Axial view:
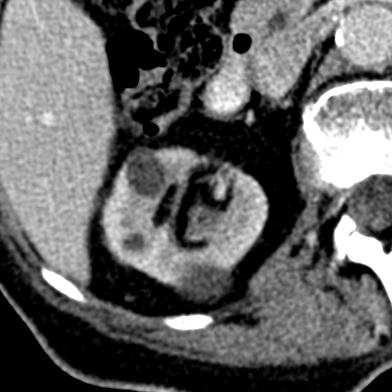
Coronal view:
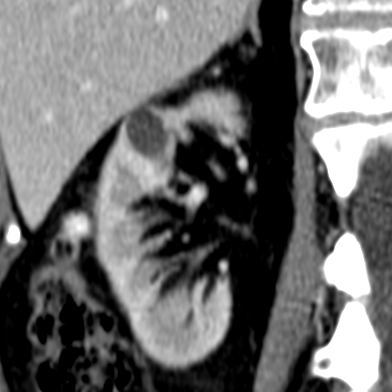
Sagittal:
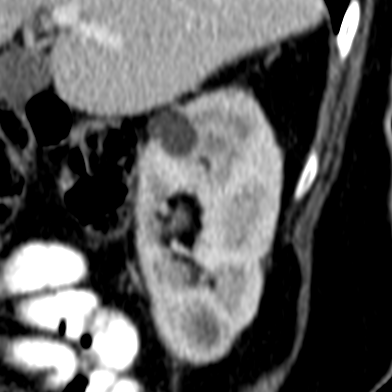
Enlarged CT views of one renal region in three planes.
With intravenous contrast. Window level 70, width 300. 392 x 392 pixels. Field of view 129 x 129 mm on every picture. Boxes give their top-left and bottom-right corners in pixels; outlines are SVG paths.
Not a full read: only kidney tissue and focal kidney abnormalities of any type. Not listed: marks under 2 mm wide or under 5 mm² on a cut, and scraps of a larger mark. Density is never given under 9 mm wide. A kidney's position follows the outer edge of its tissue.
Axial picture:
Right kidney tissue: in two parts, outline M123 169H126L128 174L130 186L138 194L150 196L152 198L159 197L157 204V221L159 223H165V225L169 227L171 241L179 249L187 252H202L212 244V230L216 219L228 208L229 203L232 201L231 194L233 192L235 178L243 172L251 174L253 176V182L259 186L260 191L263 192L268 201V216L261 228L259 239L255 241L251 247L245 251V255L235 263L230 274L215 268H209L207 264L195 266L180 283L179 291L167 284H161L145 274L137 272L129 266L127 262H123L120 257L110 249L108 235L104 233V215L108 213V203L110 197L114 195V184L118 178V174Z and outline M162 149H183L185 151H193L198 156V163L189 172L181 176L171 184L166 185L165 177L167 174V171L155 157V152L160 151Z.
The right kidney has a focal lesion of 7 x 6 mm, lateral part, at x1=122 y1=231 x2=147 y2=251.
Focal lesion of the right kidney, anterolateral part, 17 x 13 mm, outline M137 149H154L155 156L167 170L165 184L155 198L137 194L128 183L126 164L129 157Z; mean about 10 HU, close to water in density.
The right kidney has a focal lesion of 18 x 13 mm, posterior part, outline M204 264H208L210 268H216L226 272L233 279V289L219 301H193L185 297L180 292V282L188 274V272L194 266H202Z; mean about 15 HU, close to water in density.
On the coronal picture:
Right kidney tissue: outline M207 94H223L228 96L234 102L237 113L242 117L245 130L223 129L217 125L187 126L185 132L174 141L172 168L158 189L148 196L141 215V220L148 250L157 263L163 280L161 292L163 294H167L177 289H204L210 291L214 286L228 280L231 282L230 311L220 341L214 350L193 363L169 364L158 359L143 347L130 317L115 293L107 268L100 256L97 192L103 167L109 158L110 149L119 137L121 127H126L134 146L146 156L153 157L162 155L167 140L166 131L154 109L159 107H184L198 97Z.
- Focal lesion of the right kidney, lateral part, 17 x 12 mm, outline M134 111H152L163 122L167 135L163 155L148 157L139 152L133 146L127 133L126 122L130 113Z.
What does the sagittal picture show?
Right kidney tissue: outline M230 85L244 88L254 97L269 126L274 131V141L283 167L278 222L269 256L262 260V287L256 309L257 316L230 347L219 356L208 361H191L172 349L165 341L153 315L151 297L145 281L137 238L136 214L139 172L144 157V148L150 139L158 140L170 155L181 157L187 156L190 149L196 145V130L193 123L179 111L178 107L203 93Z.
- 18 x 14 mm focal lesion of the right kidney, anterior part, outline M158 111H180L193 122L196 129V146L190 150L188 156L180 157L169 155L162 145L150 136L148 126L153 115Z.
- Focal lesion of the right kidney, at x1=201 y1=320 x2=219 y2=344; only its edge is cut here.
The focal lesion at x1=124 y1=147 x2=169 y2=200 (axial), x1=124 y1=109 x2=169 y2=159 (coronal) and x1=146 y1=109 x2=198 y2=159 (sagittal) is one and the same: right kidney, anterolateral part, at the junction of the mid portion and upper pole, transverse 13 mm, AP 16 mm, craniocaudal 15 mm.